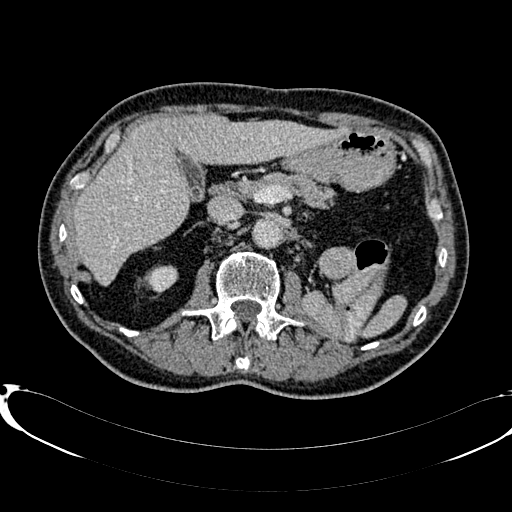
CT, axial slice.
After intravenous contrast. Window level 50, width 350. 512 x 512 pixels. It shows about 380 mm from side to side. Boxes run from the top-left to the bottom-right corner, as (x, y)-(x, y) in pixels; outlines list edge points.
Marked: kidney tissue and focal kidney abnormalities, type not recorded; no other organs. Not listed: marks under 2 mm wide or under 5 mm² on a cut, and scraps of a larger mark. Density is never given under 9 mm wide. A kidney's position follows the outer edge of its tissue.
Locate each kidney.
The right renal parenchyma is at (142, 263)-(181, 294), at the level of its upper third. No left kidney on this image.
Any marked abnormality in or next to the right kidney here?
No. No focal lesion is recorded in the right kidney on this cut.
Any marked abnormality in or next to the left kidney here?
No.